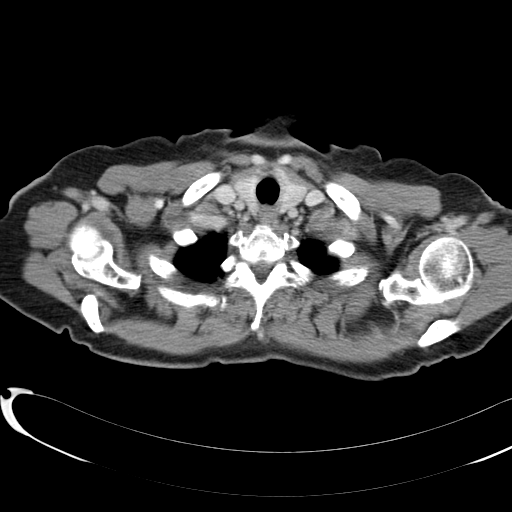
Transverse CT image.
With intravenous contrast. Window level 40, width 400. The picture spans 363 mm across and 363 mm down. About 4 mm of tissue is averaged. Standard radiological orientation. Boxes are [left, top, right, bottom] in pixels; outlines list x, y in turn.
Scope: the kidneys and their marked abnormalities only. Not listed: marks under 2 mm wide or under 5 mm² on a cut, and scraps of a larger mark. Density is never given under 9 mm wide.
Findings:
The slice lies above the level of the kidneys, by about 25 cm; no kidney tissue is cut.